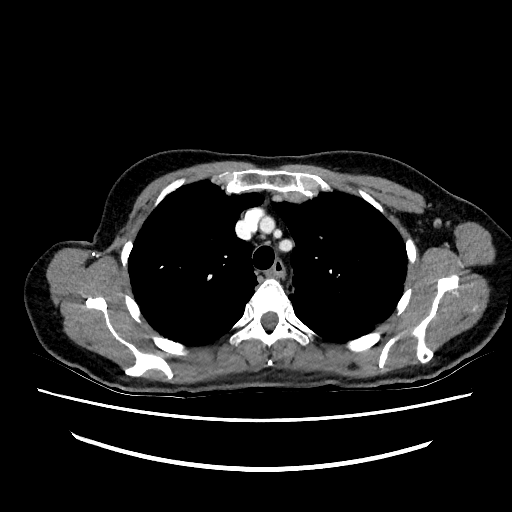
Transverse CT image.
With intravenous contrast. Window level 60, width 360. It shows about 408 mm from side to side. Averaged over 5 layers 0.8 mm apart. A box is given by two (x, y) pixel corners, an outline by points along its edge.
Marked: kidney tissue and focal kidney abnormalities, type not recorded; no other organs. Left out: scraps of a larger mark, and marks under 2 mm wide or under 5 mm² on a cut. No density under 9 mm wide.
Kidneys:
The slice lies above the level of the kidneys, by roughly 20 cm; no kidney tissue is cut.